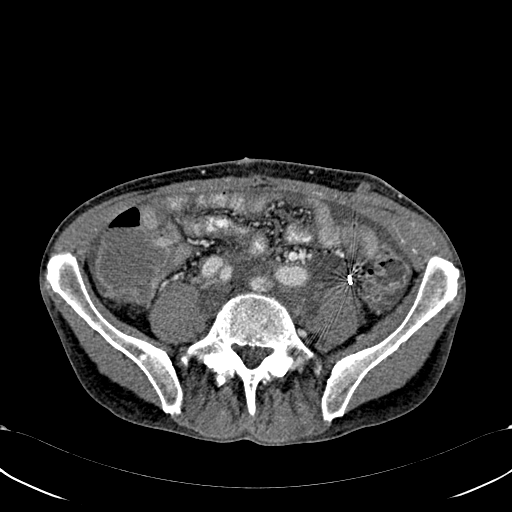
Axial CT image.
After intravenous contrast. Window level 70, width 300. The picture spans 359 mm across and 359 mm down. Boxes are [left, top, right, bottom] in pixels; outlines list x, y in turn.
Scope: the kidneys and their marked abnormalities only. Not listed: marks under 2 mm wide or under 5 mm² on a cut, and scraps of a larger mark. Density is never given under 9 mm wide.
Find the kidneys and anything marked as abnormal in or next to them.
The slice lies below the level of the kidney, by roughly 3 cm; no kidney tissue is cut.